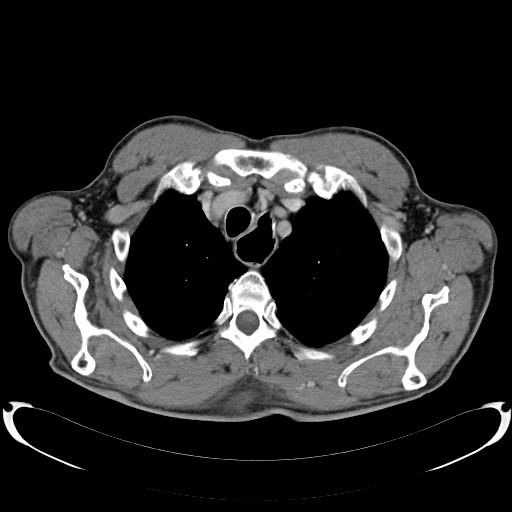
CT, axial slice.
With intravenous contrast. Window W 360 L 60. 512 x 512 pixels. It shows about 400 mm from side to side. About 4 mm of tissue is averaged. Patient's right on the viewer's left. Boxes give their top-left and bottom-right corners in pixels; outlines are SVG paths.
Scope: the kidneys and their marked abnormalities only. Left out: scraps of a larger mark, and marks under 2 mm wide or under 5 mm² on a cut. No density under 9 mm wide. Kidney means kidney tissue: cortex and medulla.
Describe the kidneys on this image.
This slice is about 18 cm above the level of the kidneys and shows no kidney.